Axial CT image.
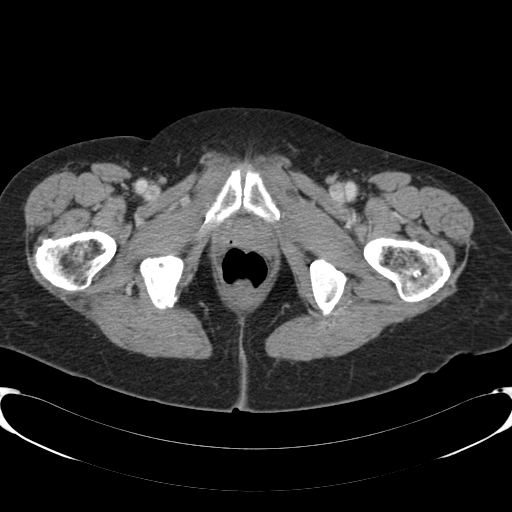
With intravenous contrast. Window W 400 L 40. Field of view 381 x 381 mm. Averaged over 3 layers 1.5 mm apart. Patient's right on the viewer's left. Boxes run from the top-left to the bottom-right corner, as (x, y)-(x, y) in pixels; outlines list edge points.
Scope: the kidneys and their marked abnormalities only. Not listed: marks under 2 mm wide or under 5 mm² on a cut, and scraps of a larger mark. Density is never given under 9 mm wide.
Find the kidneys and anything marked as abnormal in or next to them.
This slice is roughly 17 cm below the level of the kidneys and shows no kidney.